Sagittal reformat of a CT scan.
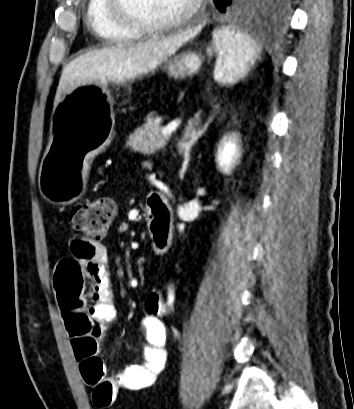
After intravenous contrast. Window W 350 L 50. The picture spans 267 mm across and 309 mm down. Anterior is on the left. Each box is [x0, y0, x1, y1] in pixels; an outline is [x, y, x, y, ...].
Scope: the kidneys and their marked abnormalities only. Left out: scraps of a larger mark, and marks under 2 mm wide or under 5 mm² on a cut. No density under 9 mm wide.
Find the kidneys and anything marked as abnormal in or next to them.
Left kidney [213, 136, 240, 174].
The left kidney shows no marked focal lesion here.